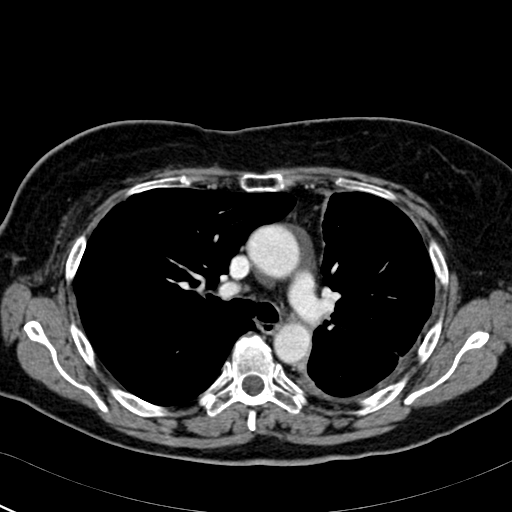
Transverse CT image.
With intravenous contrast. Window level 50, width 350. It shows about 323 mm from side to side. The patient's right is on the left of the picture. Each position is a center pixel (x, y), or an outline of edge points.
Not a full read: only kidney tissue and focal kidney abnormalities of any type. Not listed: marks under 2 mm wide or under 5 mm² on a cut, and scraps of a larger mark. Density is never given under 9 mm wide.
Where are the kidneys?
No kidney is on this slice, which lies roughly 17 cm above the level of the kidneys.
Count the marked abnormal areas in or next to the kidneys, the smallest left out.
None.